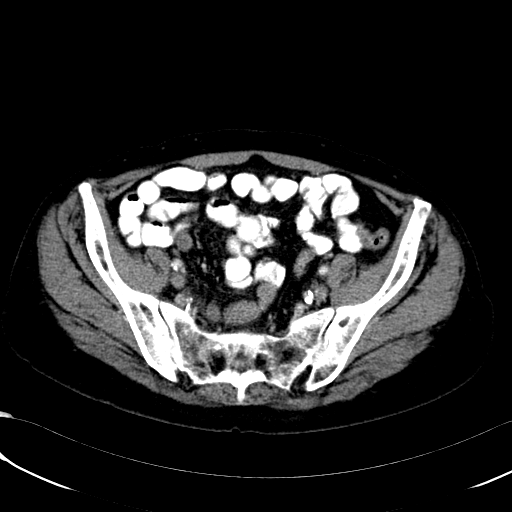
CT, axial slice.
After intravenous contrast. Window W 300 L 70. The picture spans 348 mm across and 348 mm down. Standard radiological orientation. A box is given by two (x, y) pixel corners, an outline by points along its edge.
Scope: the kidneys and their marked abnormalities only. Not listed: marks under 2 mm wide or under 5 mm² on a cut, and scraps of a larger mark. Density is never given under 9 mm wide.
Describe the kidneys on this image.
No kidney is on this slice, which lies roughly 8 cm below the level of the kidneys.